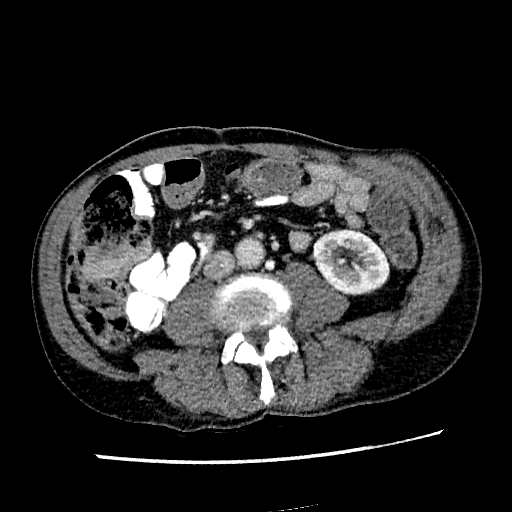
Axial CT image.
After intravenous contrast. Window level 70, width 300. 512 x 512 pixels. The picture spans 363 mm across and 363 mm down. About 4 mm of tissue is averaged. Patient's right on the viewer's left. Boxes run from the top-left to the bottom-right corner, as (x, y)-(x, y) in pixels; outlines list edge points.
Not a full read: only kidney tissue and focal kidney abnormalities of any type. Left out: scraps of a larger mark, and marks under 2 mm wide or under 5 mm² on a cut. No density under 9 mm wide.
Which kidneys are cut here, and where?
No right kidney on this image. Left kidney tissue: (311, 228)-(391, 297), cut through its lower pole.
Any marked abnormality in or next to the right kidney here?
No.
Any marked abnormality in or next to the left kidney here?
No. No focal abnormality is recorded in the left kidney on this cut.